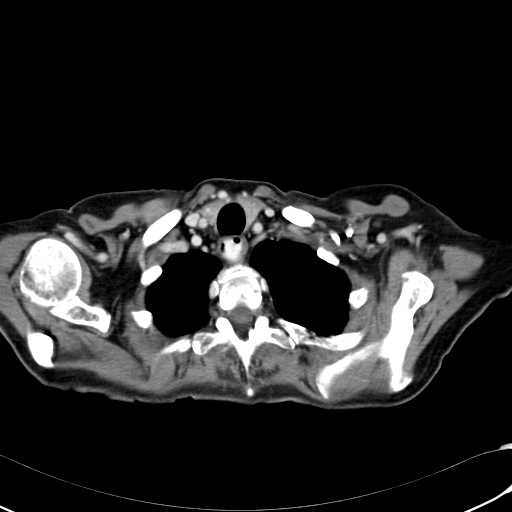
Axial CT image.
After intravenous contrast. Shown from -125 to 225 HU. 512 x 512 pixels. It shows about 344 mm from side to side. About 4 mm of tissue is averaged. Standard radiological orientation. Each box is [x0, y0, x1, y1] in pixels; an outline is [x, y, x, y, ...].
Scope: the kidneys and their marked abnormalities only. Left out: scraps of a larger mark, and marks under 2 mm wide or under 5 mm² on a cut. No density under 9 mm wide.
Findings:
The slice lies above the level of the kidneys, by roughly 22 cm; no kidney tissue is cut.